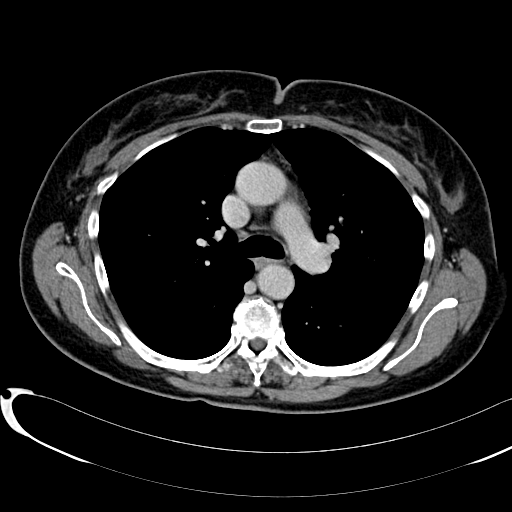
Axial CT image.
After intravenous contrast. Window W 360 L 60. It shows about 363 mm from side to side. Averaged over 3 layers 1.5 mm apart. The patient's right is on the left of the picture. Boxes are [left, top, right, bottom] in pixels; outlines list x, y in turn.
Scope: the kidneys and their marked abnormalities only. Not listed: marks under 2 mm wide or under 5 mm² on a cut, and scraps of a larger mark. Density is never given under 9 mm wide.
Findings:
The slice lies above the level of the kidneys, by about 16 cm; no kidney tissue is cut.